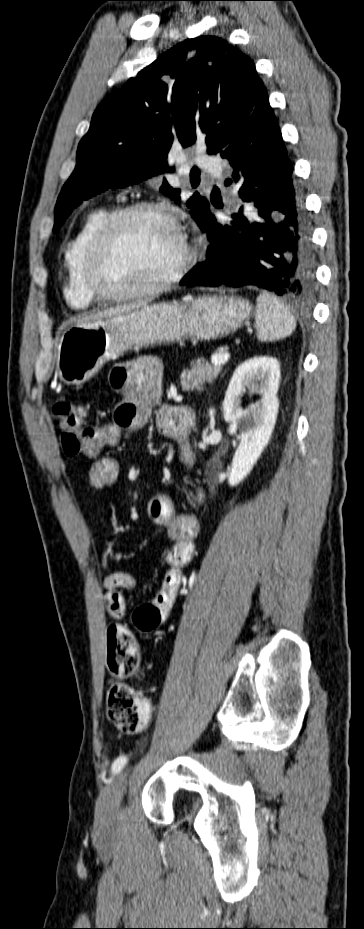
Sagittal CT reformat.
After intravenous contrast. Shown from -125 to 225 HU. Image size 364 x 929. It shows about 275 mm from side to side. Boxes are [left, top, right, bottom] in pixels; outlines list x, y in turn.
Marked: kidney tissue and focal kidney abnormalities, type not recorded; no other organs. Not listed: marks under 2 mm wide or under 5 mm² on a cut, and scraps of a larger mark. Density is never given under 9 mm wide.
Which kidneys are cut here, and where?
Left kidney tissue: outline [255, 355, 271, 355, 279, 361, 280, 383, 278, 390, 278, 414, 276, 416, 275, 425, 267, 445, 259, 456, 257, 462, 251, 468, 249, 474, 241, 482, 237, 484, 230, 484, 230, 468, 233, 463, 235, 451, 241, 441, 241, 433, 246, 432, 247, 427, 252, 426, 255, 423, 255, 422, 252, 412, 250, 411, 247, 415, 242, 415, 236, 424, 227, 423, 223, 418, 223, 399, 225, 397, 227, 387, 229, 385, 231, 377, 234, 374, 234, 371, 244, 361, 250, 359].
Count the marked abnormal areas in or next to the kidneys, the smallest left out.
One.
The left kidney has a lesion of 18 mm, interpolar region, at [235, 410, 256, 434]; about 30 HU inside, lower than the kidney tissue beside it (about 125 HU).